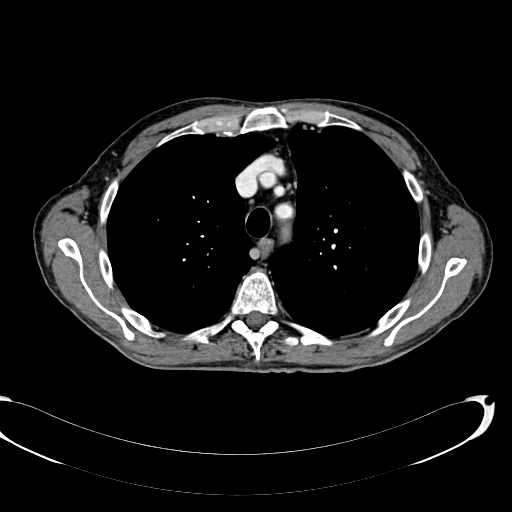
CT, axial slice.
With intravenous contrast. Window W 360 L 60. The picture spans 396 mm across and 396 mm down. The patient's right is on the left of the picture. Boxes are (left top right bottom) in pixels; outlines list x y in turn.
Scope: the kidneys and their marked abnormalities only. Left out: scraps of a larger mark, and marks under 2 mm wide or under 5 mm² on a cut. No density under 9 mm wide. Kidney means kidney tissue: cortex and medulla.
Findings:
This slice is roughly 19 cm above the level of the kidney and shows no kidney.